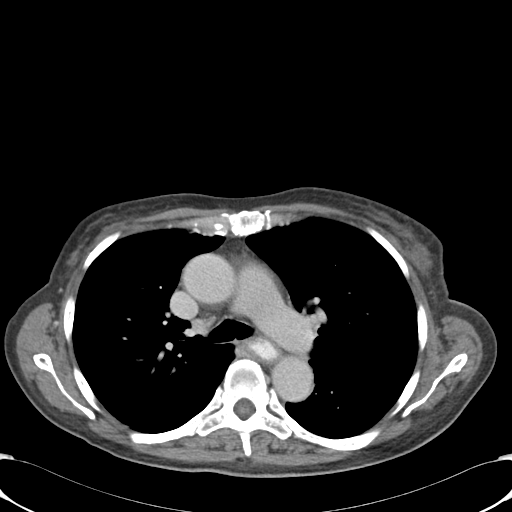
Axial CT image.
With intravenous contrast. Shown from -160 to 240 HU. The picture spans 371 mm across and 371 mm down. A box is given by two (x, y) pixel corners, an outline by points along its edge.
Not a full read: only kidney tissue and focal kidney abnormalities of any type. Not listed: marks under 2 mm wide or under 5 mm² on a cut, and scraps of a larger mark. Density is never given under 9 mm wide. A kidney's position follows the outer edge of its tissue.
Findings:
The slice lies above the level of the kidneys, by roughly 20 cm; no kidney tissue is cut.